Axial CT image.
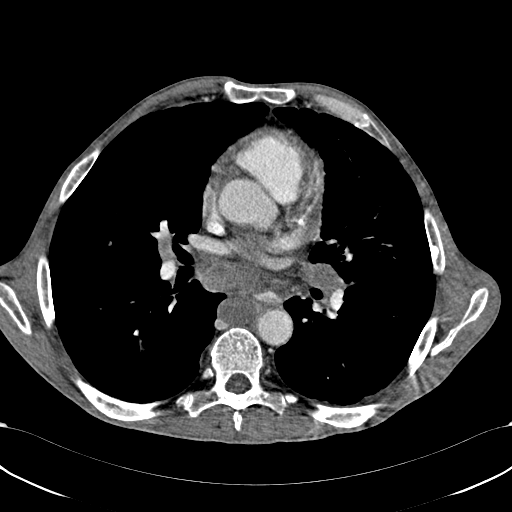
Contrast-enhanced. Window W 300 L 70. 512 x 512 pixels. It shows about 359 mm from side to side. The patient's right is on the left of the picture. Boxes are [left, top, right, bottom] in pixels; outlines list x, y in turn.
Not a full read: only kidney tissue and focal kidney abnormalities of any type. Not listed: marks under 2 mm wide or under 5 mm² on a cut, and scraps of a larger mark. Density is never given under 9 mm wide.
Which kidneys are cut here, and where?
The slice lies above the level of the kidney, by about 17 cm; no kidney tissue is cut.
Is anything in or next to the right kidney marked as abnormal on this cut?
No.
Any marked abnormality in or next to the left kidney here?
No.